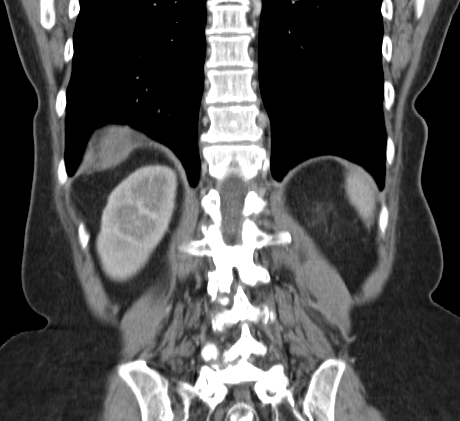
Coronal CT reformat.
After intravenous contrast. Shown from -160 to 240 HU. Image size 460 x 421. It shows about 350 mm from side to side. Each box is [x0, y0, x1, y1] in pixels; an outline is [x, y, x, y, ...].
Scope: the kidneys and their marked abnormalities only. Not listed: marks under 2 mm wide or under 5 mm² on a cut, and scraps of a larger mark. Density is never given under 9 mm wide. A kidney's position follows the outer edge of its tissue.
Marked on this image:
Right kidney tissue: outline [144, 166, 165, 166, 172, 170, 176, 178, 176, 191, 171, 221, 164, 235, 153, 251, 143, 262, 140, 268, 134, 271, 126, 278, 114, 278, 107, 271, 104, 270, 102, 259, 97, 246, 97, 240, 103, 228, 103, 211, 108, 199, 123, 180, 136, 170]. No left kidney on this image.
No focal lesion is recorded in the right kidney on this cut.